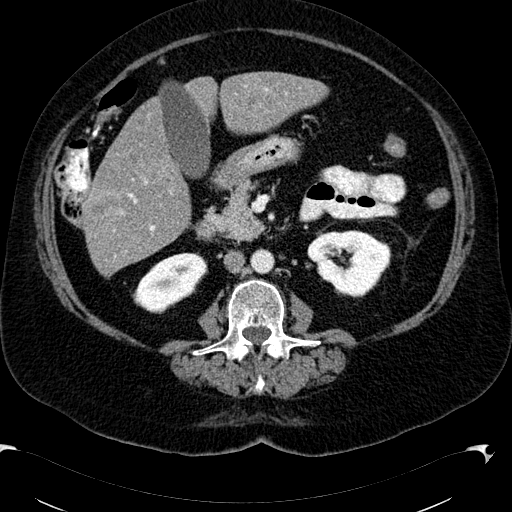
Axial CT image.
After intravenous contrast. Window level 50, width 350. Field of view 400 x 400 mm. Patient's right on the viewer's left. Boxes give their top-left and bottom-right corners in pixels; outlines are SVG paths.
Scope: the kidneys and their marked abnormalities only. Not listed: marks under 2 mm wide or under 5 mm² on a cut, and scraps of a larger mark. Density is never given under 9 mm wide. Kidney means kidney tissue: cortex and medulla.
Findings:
Right kidney tissue: outline M183 253H191L200 256L204 260L206 265V273L198 281L192 293H190L186 297L181 298L173 305L167 307L164 311H151L141 305V303L137 300V289L140 286L141 280L159 262L169 257Z, at the level of its lower third. Left kidney tissue: outline M332 232L366 233L374 237L377 241L385 244L389 248L388 265L381 272L376 283L372 286L369 291L363 294L362 296H352L351 294L340 292L338 289L335 288V286L332 283L328 282L319 274L316 263L308 256V247L316 238L322 236L323 234Z.
No focal abnormality is marked in either kidney on this image.